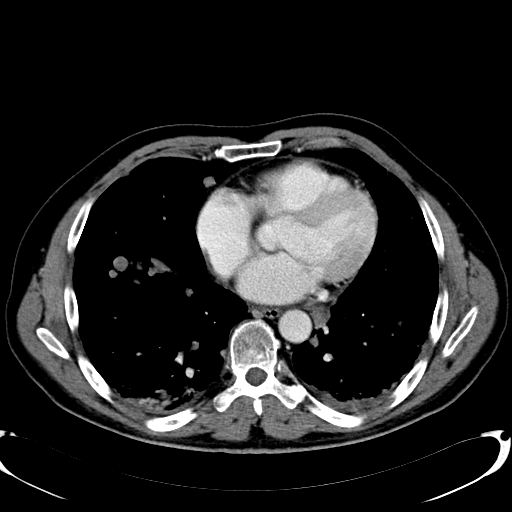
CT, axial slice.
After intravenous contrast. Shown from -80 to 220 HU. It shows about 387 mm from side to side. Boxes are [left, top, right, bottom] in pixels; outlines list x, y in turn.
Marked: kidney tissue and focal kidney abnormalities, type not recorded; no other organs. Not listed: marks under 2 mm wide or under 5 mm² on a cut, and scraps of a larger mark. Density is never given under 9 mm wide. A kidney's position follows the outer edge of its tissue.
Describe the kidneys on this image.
The slice lies above the level of the kidney, by roughly 9 cm; no kidney tissue is cut.